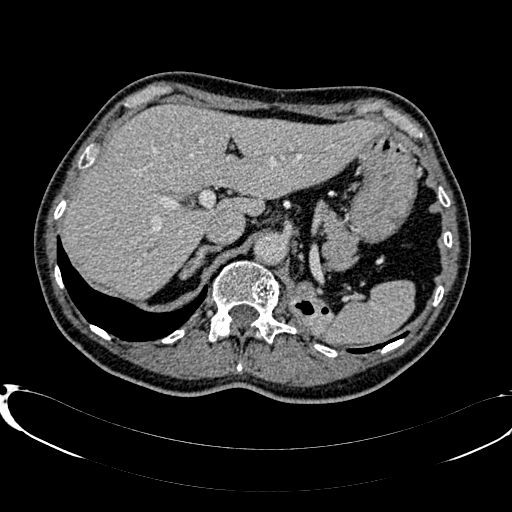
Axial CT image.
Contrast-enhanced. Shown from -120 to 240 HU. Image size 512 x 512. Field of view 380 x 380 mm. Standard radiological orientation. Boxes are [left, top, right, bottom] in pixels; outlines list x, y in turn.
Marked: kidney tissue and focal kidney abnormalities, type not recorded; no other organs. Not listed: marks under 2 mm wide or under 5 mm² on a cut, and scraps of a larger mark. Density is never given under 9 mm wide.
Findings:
No kidney is on this slice, which lies about 3 cm above the level of the kidney.